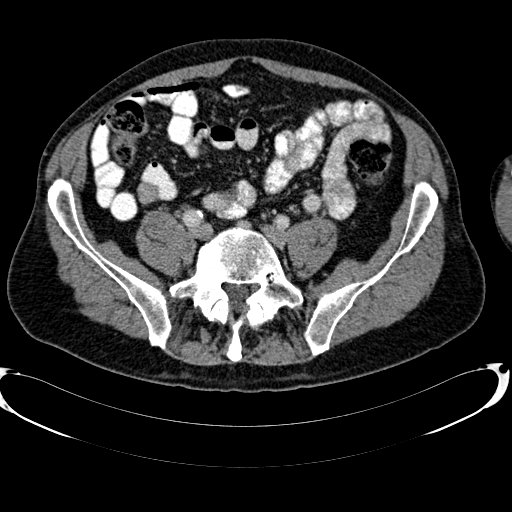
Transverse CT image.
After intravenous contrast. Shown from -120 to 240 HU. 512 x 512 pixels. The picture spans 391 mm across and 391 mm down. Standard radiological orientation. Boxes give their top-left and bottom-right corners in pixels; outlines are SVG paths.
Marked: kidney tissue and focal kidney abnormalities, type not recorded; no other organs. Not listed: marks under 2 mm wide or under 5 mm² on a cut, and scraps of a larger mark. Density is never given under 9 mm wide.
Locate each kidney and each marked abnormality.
This slice is roughly 4 cm below the level of the kidneys and shows no kidney.